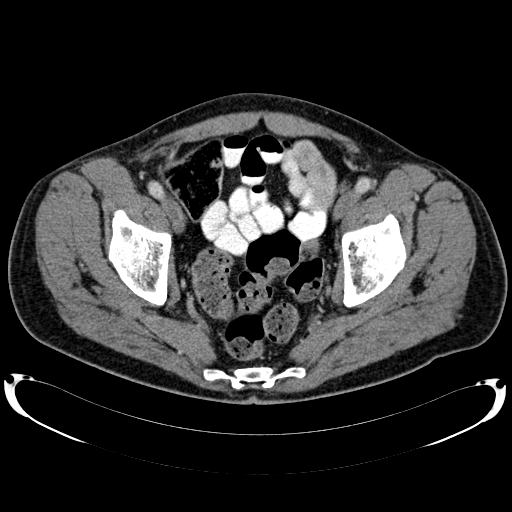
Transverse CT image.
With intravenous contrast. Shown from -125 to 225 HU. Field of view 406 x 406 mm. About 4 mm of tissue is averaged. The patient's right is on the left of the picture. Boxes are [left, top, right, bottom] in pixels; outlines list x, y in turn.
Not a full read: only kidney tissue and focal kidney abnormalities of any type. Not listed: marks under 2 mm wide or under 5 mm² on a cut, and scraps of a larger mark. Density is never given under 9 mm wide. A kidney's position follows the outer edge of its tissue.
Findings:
The slice lies below the level of the kidneys, by about 15 cm; no kidney tissue is cut.